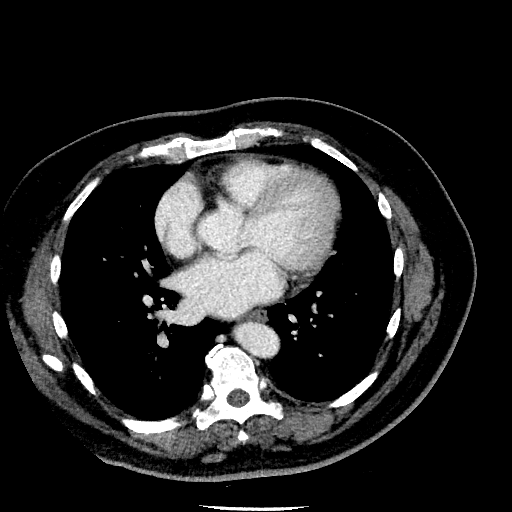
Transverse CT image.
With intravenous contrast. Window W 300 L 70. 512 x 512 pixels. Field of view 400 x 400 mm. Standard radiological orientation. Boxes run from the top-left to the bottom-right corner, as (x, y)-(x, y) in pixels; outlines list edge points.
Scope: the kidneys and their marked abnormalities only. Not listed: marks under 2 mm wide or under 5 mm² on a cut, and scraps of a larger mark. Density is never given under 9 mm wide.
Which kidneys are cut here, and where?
No kidney is on this slice, which lies roughly 8 cm above the level of the kidney.
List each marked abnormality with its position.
None.